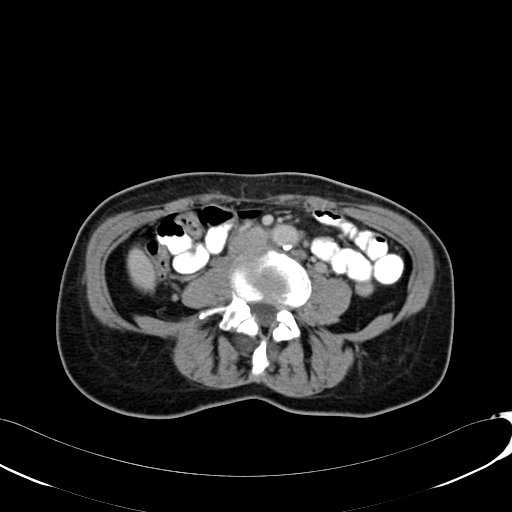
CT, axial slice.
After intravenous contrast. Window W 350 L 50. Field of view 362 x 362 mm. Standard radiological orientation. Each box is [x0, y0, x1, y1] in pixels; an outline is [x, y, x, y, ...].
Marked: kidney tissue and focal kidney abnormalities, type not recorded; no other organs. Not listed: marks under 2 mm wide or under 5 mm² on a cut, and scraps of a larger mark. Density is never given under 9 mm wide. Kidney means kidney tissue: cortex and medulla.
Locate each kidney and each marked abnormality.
The slice lies below the level of the kidneys, by less than 3 cm; no kidney tissue is cut.